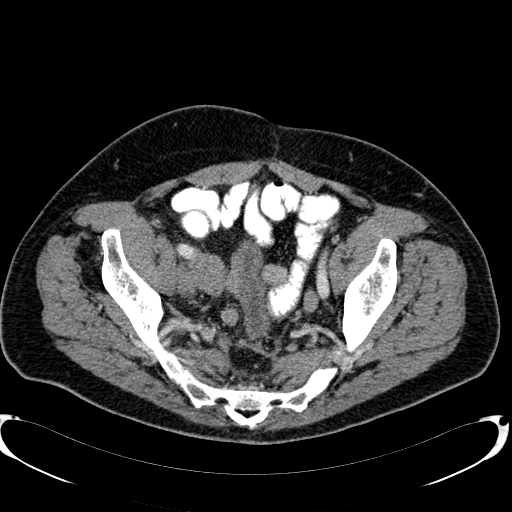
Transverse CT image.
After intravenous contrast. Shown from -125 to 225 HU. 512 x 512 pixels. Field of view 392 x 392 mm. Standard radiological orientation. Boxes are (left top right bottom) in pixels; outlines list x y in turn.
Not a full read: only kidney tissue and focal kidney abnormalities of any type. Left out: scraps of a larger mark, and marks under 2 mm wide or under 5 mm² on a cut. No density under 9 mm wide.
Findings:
The slice lies below the level of the kidneys, by about 10 cm; no kidney tissue is cut.